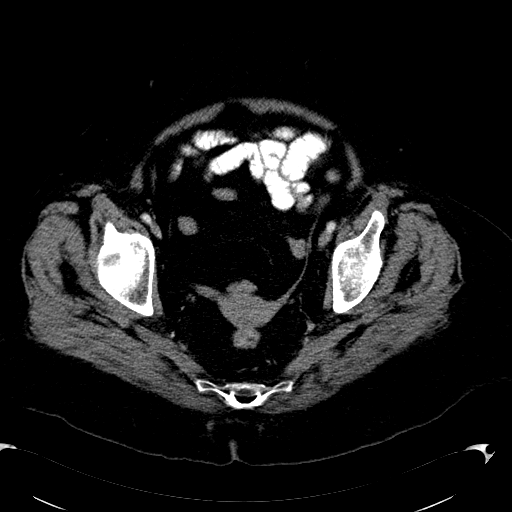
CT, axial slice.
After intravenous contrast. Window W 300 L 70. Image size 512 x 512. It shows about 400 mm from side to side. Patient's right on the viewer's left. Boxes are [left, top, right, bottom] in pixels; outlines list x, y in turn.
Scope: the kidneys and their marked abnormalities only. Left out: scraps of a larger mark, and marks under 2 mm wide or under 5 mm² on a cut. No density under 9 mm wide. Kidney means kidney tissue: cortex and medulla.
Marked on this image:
The slice lies below the level of the kidneys, by about 14 cm; no kidney tissue is cut.